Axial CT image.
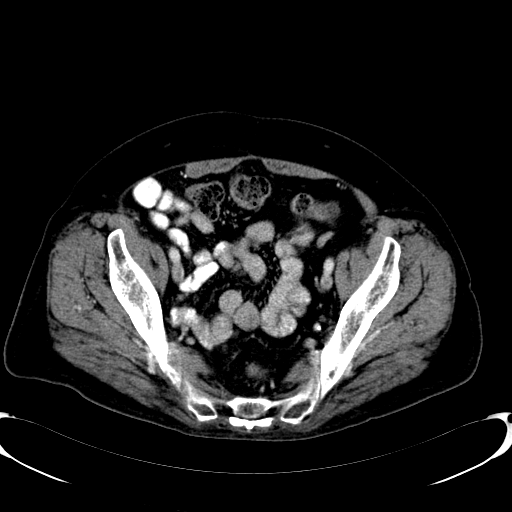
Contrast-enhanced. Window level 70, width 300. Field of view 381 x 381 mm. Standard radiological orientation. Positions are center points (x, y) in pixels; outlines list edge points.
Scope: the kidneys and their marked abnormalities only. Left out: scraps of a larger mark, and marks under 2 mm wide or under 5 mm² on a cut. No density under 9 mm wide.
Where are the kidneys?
This slice is about 8 cm below the level of the kidney and shows no kidney.
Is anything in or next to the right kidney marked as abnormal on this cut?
No.
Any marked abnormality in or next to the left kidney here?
No.